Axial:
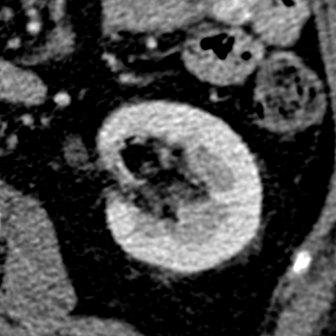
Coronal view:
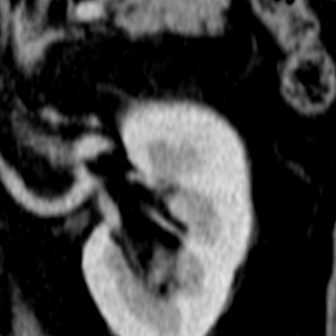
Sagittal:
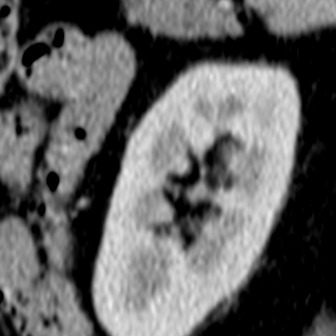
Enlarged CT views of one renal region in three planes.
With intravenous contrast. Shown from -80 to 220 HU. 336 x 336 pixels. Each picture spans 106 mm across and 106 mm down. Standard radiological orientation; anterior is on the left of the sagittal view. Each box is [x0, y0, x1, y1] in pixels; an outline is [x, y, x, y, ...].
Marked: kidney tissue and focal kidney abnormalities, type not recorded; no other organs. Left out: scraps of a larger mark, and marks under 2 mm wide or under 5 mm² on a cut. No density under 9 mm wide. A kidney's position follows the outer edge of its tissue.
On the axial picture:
Left kidney [93, 99, 266, 278], cut through its interpolar region.
The left kidney shows no marked abnormality here.
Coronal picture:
Left kidney [78, 99, 256, 335].
The left kidney shows no marked abnormality here.
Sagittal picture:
The left renal parenchyma is at [90, 59, 304, 335].
The left kidney shows no marked abnormality here.